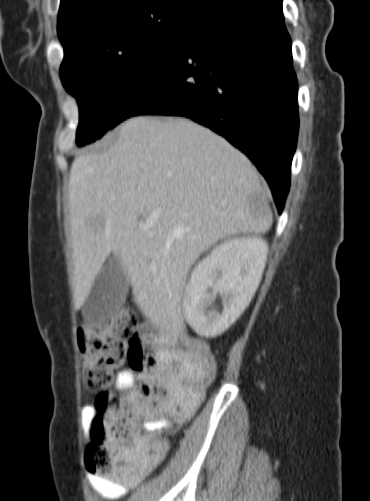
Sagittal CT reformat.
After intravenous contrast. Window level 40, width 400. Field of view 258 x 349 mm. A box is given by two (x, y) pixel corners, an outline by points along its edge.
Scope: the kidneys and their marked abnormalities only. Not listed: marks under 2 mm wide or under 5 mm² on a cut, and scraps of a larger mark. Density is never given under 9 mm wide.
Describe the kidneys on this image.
Right kidney tissue: outline (251, 237) (258, 237) (264, 240) (268, 250) (265, 266) (262, 272) (262, 278) (258, 288) (253, 295) (251, 301) (239, 318) (222, 335) (212, 338) (205, 338) (199, 335) (193, 329) (187, 322) (185, 316) (184, 299) (186, 294) (186, 285) (190, 278) (190, 275) (197, 264) (218, 245) (234, 238).
The right kidney shows no marked focal abnormality here.